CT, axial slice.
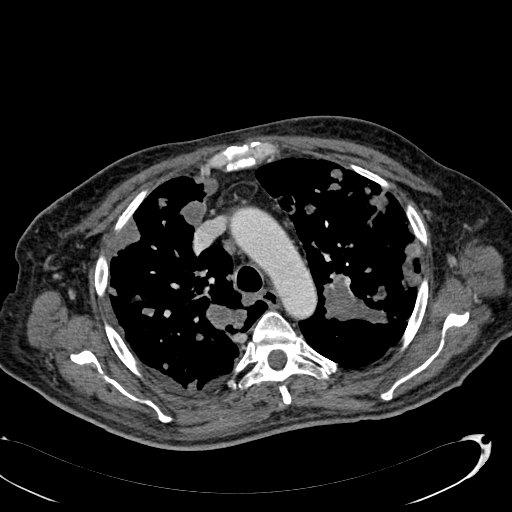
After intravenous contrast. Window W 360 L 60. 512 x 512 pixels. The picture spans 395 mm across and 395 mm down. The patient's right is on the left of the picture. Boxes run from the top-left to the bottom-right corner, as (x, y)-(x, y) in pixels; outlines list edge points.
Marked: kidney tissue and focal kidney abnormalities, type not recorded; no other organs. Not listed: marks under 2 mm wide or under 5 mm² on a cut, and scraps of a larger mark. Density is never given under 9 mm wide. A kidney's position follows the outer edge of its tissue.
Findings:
The slice lies above the level of the kidneys, by roughly 18 cm; no kidney tissue is cut.